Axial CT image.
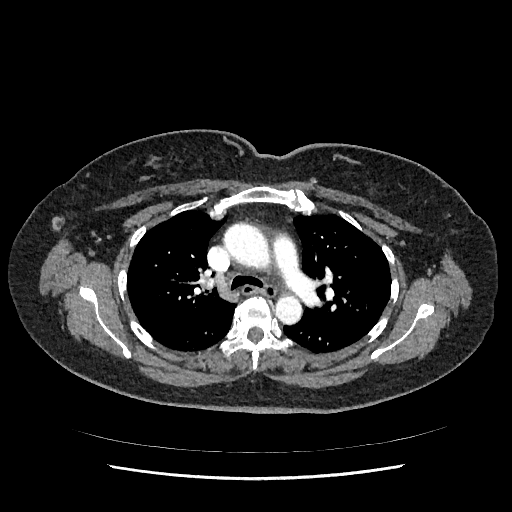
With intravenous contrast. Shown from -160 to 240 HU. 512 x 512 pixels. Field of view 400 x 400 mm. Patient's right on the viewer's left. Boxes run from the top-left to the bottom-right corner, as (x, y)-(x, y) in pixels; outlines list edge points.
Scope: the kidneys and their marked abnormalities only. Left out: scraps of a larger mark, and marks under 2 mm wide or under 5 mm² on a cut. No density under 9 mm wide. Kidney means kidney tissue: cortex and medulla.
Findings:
This slice is roughly 15 cm above the level of the kidneys and shows no kidney.